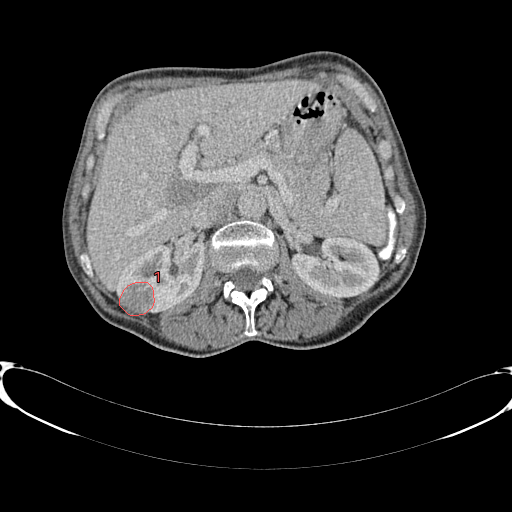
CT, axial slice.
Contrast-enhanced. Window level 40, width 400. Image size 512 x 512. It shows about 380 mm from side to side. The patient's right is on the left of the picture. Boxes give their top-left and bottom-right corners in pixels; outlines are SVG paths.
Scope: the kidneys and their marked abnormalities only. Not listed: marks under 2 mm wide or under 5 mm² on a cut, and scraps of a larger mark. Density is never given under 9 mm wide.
Right kidney tissue: outline M186 241H193L194 243L202 241L205 245V265L203 266V272L197 290L185 303L166 311H161L157 313H146L151 307L153 302L152 291L147 284H136L129 287L125 291L120 302L117 298V291L121 275L123 274L125 268L136 257L142 255L144 252L149 251L152 248L159 247L160 245H163L164 247L171 248L174 252L178 247H181Z. The left renal parenchyma is at x1=290 y1=235 x2=381 y2=301, at the level of its mid portion.
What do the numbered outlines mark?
1. Abnormality of the right kidney, posterolateral part, 26 x 22 mm, about 65 HU inside, lower than the kidney tissue beside it (about 135 HU).